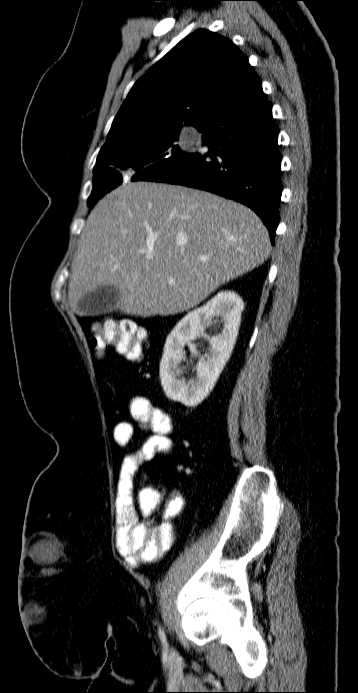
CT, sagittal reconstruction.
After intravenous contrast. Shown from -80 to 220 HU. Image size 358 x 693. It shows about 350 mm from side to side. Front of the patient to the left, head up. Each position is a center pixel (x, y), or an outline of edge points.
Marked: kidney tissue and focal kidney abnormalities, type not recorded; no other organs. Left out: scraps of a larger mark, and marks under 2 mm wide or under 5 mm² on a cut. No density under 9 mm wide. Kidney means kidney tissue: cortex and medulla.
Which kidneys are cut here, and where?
Right kidney tissue: outline (222, 292) (233, 292) (242, 299) (243, 310) (241, 312) (241, 321) (237, 335) (235, 338) (232, 351) (209, 392) (204, 399) (197, 405) (188, 406) (180, 401) (176, 401) (169, 398) (163, 388) (160, 378) (160, 365) (162, 357) (164, 355) (164, 347) (169, 335) (176, 326) (176, 324) (182, 318) (190, 312) (194, 312) (195, 309) (200, 309) (205, 306).
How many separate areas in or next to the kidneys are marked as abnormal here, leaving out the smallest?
None.
No lesion is recorded in the right kidney on this cut.